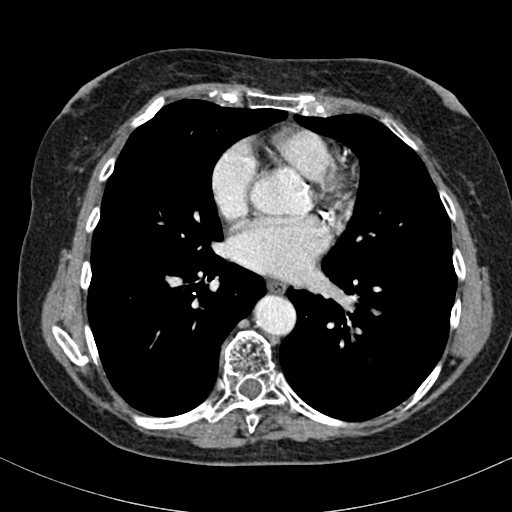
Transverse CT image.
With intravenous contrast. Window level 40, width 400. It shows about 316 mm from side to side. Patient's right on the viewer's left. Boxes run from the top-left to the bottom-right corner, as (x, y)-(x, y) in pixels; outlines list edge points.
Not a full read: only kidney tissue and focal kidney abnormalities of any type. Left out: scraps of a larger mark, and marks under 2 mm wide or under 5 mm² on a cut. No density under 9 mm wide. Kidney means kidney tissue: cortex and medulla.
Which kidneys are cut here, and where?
No kidney is on this slice, which lies about 5 cm above the level of the kidneys.
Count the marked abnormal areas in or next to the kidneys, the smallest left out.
None.